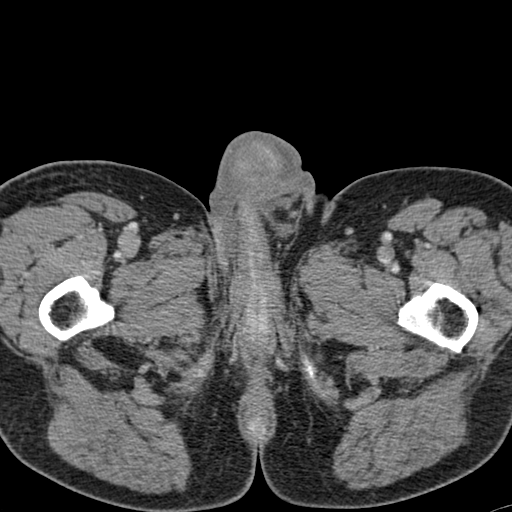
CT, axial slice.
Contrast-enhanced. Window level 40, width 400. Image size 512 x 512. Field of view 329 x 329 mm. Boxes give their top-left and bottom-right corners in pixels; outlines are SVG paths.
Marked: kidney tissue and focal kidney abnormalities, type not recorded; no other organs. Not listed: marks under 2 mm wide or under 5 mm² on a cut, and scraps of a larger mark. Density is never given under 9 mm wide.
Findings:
No kidney is on this slice, which lies about 22 cm below the level of the kidneys.